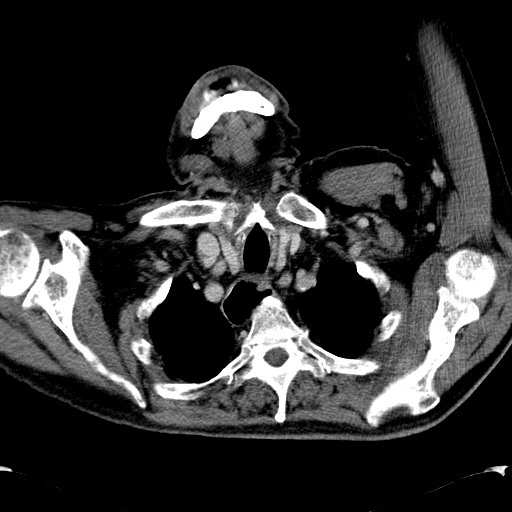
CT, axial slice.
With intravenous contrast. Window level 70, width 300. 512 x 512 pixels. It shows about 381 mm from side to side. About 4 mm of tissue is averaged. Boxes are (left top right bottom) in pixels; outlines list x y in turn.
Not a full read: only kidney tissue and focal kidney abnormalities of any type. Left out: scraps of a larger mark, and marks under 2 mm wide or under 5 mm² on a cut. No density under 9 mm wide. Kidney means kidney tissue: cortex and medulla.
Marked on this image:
This slice is roughly 24 cm above the level of the kidneys and shows no kidney.